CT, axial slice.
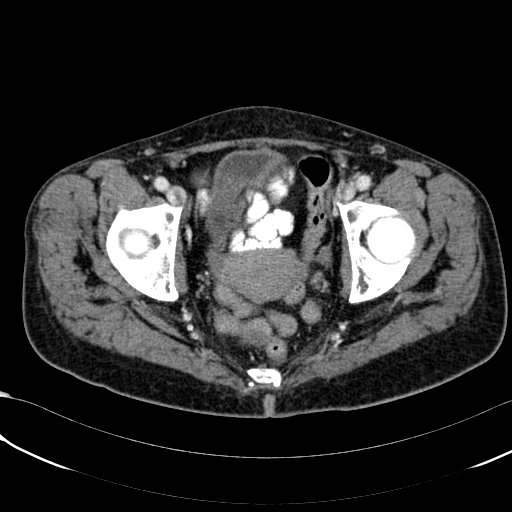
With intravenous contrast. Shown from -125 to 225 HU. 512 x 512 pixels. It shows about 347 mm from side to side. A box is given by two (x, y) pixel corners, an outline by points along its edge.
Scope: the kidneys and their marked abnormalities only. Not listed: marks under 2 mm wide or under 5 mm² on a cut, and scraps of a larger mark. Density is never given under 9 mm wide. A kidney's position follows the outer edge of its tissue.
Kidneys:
No kidney is on this slice, which lies about 12 cm below the level of the kidneys.